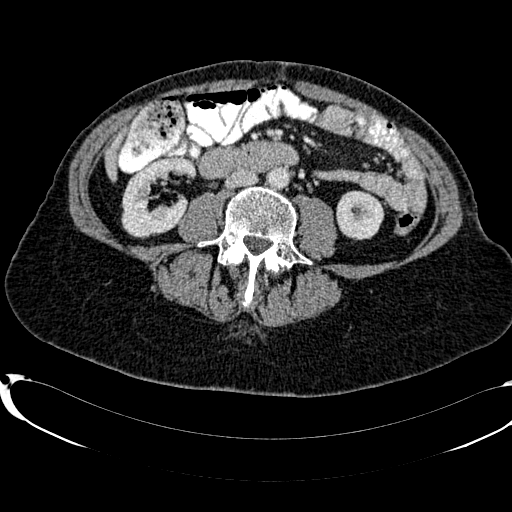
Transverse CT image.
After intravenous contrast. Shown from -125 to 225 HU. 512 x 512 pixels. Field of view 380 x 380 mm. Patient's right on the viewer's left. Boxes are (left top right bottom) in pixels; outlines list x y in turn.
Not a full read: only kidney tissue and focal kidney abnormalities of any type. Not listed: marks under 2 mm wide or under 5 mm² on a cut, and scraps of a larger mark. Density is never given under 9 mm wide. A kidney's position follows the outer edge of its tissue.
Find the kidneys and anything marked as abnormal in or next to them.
Right kidney tissue: outline (165 159 183 159 186 160 188 163 192 163 195 169 195 177 192 175 190 176 187 174 178 174 176 171 169 171 167 178 160 178 156 183 152 184 151 193 148 196 148 209 153 210 159 206 169 207 173 205 179 198 185 198 187 201 185 212 179 219 178 224 174 228 168 230 167 232 153 233 148 234 147 236 136 236 135 234 129 233 125 229 123 222 123 198 128 183 133 177 142 172 148 166), cut through its middle third. Left kidney tissue: outline (350 191 362 191 363 193 372 195 380 202 381 206 383 207 383 221 381 222 377 232 372 237 354 238 342 232 340 223 338 222 337 210 342 197 345 194 349 193), at the level of its lower third.
No focal abnormality is marked in either kidney on this image.